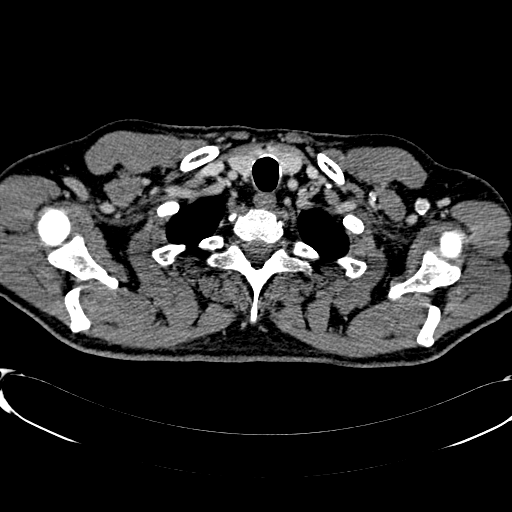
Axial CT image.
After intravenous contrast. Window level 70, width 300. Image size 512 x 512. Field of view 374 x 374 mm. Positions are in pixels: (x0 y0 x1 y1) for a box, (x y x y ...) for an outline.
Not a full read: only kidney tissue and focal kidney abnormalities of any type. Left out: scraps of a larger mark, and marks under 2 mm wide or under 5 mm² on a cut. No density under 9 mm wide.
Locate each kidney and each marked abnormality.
This slice is about 25 cm above the level of the kidneys and shows no kidney.